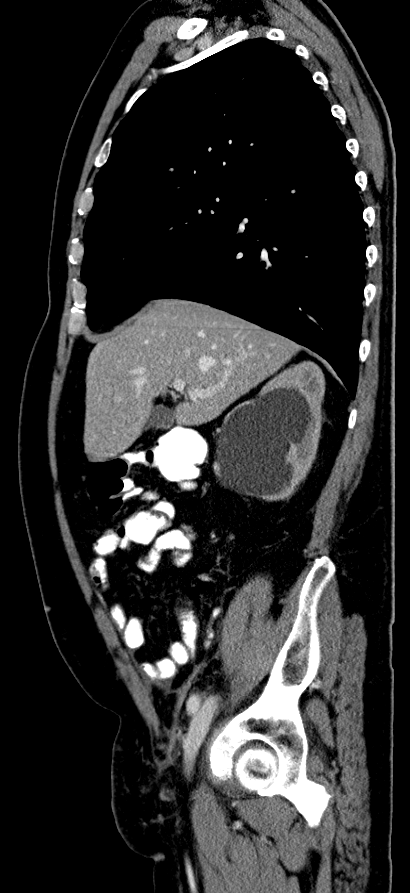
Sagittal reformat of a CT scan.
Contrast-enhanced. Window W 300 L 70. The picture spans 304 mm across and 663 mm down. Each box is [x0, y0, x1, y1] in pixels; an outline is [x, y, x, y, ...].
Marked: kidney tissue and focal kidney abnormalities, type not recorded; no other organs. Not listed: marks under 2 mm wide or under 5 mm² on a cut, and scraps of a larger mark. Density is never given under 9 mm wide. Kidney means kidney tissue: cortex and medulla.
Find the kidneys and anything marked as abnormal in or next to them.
Right kidney tissue: outline [307, 361, 315, 364, 319, 368, 325, 379, 323, 422, 321, 435, 317, 442, 317, 451, 315, 458, 305, 478, 289, 497, 284, 500, 278, 501, 265, 500, 266, 496, 278, 492, 291, 479, 291, 469, 287, 461, 288, 450, 291, 445, 304, 433, 310, 422, 311, 417, 310, 411, 305, 402, 304, 393, 299, 388, 294, 386, 287, 386, 276, 389, 268, 394, 264, 394, 262, 392, 264, 386, 281, 371, 292, 365].
No abnormality is recorded in the right kidney on this cut.